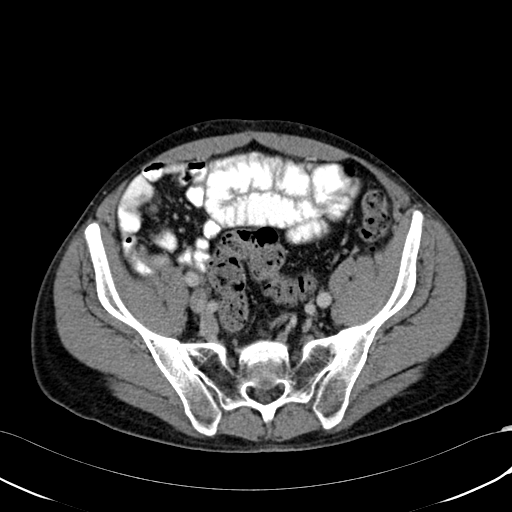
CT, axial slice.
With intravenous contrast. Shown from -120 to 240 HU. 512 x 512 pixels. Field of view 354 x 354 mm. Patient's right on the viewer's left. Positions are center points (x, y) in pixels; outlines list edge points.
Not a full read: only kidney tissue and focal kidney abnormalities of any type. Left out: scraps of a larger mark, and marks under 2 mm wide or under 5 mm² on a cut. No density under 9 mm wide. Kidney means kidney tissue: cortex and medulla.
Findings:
No kidney is on this slice, which lies about 8 cm below the level of the kidneys.